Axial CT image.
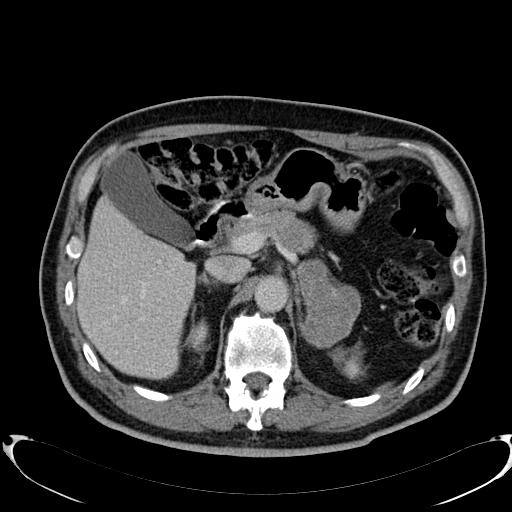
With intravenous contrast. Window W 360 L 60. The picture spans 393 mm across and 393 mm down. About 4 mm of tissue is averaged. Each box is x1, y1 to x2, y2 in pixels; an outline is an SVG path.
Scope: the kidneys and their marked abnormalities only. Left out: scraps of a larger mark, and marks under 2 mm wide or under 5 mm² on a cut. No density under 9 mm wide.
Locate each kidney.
Right kidney tissue: x1=184 y1=320 x2=209 y2=350; the slice crosses its upper pole. Left kidney x1=341 y1=356 x2=363 y2=381, cut through its upper pole.
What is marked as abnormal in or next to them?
No focal abnormality is recorded in either kidney on this cut.